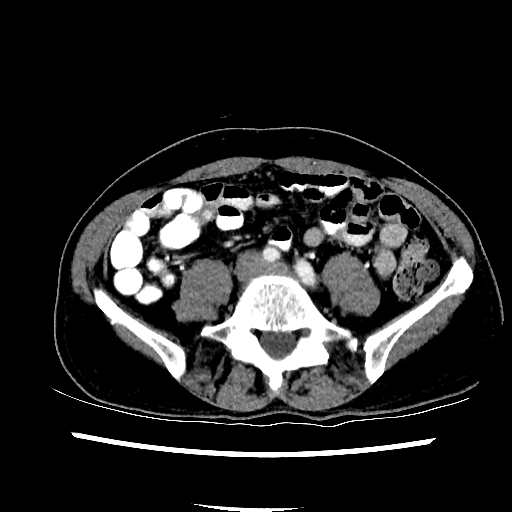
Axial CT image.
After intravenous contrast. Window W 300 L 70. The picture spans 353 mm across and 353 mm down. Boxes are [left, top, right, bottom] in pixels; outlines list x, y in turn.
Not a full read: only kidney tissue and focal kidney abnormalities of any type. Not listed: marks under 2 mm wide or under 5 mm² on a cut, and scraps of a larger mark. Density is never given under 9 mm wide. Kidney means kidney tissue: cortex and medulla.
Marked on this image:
This slice is roughly 6 cm below the level of the kidneys and shows no kidney.